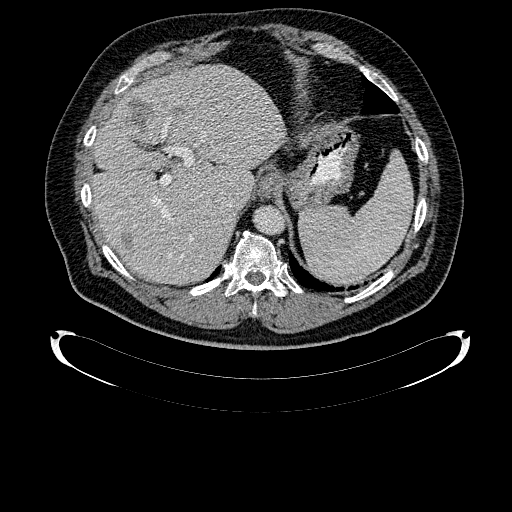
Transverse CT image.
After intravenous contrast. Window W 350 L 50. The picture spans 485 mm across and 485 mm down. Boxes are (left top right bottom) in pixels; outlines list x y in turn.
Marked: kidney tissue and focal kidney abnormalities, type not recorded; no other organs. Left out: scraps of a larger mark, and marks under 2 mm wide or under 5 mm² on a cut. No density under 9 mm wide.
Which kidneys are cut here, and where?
No kidney is on this slice, which lies roughly 4 cm above the level of the kidneys.
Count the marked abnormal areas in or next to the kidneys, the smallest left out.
None.